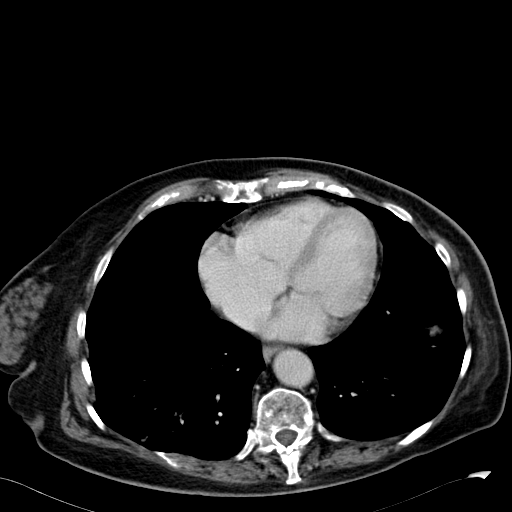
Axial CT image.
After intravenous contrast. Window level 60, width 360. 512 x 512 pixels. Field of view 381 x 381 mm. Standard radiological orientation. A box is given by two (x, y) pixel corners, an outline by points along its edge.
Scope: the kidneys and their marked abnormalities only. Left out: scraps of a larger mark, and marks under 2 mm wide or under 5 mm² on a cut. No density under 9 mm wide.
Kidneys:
This slice is about 4 cm above the level of the kidneys and shows no kidney.